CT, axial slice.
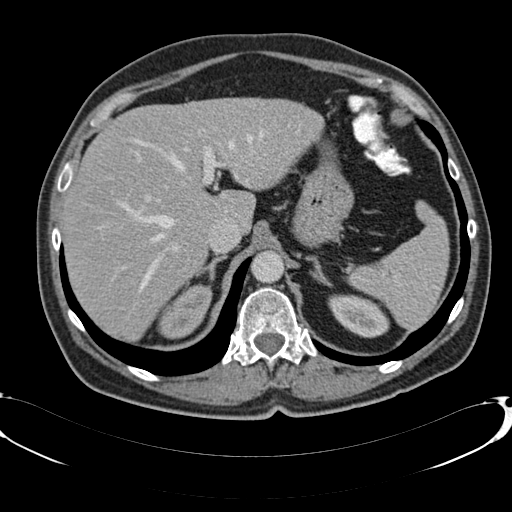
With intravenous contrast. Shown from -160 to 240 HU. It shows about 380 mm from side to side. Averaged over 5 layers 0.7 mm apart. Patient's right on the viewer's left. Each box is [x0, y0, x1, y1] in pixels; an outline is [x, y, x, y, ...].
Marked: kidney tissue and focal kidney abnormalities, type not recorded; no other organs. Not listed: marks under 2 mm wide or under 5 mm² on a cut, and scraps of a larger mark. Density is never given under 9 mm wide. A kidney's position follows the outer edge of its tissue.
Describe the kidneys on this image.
Right kidney tissue: [157, 282, 213, 340], cut through its upper pole. Left kidney [327, 293, 391, 340], at the level of its upper pole.
No lesion is recorded in either kidney on this cut.